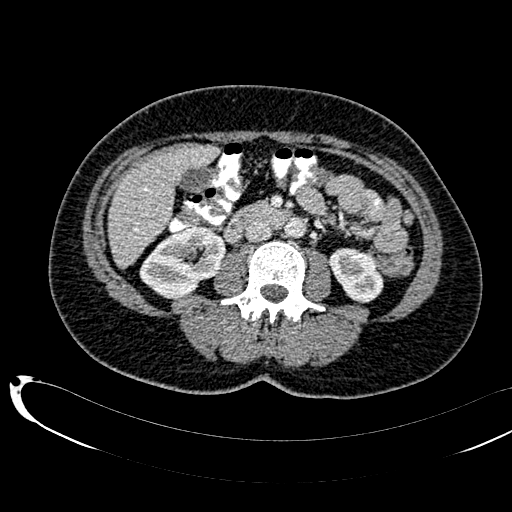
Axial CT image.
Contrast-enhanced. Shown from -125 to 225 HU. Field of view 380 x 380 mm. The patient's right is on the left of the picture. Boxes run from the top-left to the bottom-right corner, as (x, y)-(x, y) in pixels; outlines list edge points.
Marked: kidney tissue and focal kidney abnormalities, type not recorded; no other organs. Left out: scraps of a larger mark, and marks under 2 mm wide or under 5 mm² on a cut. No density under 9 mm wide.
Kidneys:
Right kidney (138, 226)-(227, 298). Left kidney (329, 247)-(384, 302), at the level of its lower third.
No abnormality is recorded in either kidney on this cut.